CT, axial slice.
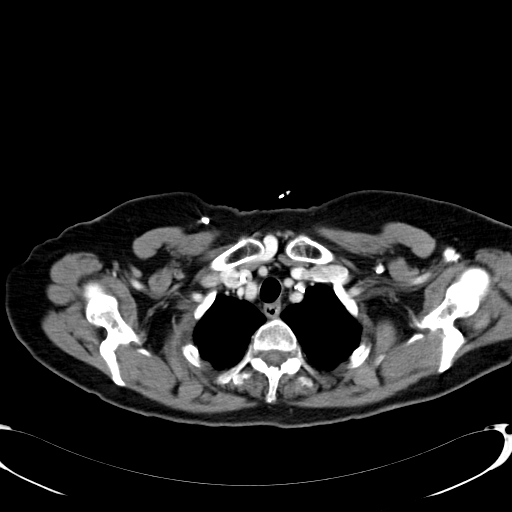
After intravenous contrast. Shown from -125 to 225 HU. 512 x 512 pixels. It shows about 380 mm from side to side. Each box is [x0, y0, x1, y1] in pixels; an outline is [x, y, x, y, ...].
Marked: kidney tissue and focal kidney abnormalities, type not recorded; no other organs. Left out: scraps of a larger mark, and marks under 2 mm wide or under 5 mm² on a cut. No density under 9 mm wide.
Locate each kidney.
This slice is roughly 24 cm above the level of the kidneys and shows no kidney.
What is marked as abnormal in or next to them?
None.